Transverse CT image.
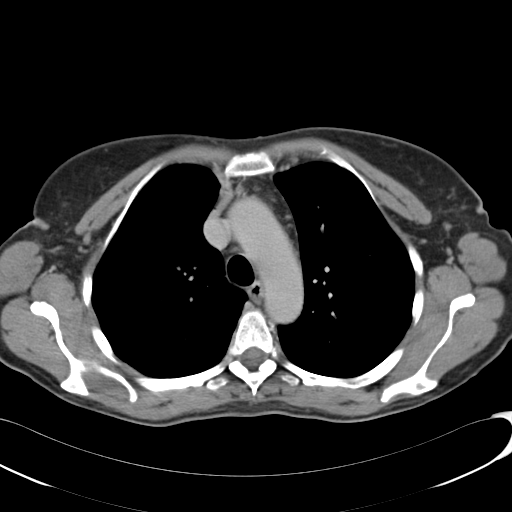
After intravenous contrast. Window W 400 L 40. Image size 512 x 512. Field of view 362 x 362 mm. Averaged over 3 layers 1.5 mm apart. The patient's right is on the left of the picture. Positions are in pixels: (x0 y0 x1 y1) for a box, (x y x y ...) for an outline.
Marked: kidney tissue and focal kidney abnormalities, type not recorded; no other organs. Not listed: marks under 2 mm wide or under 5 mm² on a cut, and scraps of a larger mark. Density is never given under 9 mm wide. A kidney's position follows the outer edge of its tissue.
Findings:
No kidney is on this slice, which lies roughly 15 cm above the level of the kidneys.